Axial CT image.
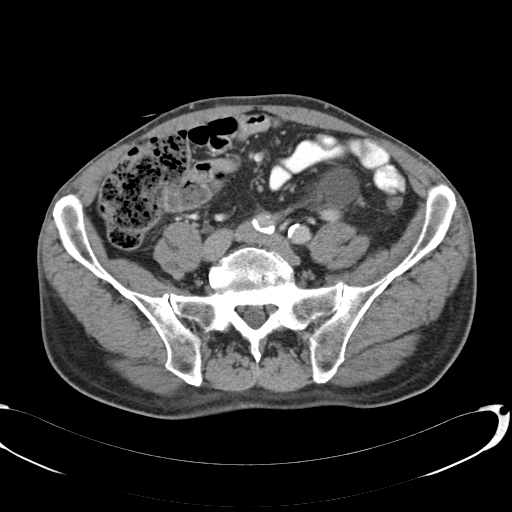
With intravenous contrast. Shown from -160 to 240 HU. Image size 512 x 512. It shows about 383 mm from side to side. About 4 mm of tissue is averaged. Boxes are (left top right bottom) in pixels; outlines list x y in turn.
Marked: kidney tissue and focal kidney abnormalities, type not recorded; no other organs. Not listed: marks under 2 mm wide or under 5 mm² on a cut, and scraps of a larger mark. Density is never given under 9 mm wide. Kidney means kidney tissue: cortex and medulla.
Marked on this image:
The right kidney is not seen on this cut. Left kidney tissue: (313 204 344 225), cut through its lower third.
The left kidney shows no marked focal abnormality here.